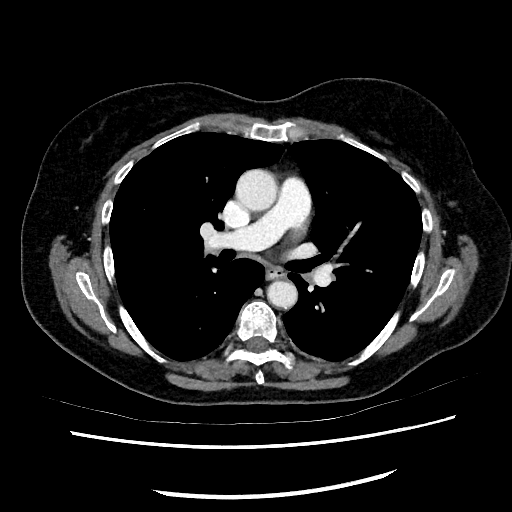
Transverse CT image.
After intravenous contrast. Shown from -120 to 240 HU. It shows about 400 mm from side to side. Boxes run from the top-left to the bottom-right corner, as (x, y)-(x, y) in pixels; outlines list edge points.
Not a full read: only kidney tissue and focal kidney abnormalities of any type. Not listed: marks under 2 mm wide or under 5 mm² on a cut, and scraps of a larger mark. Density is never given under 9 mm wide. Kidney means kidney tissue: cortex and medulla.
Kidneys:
This slice is about 12 cm above the level of the kidneys and shows no kidney.